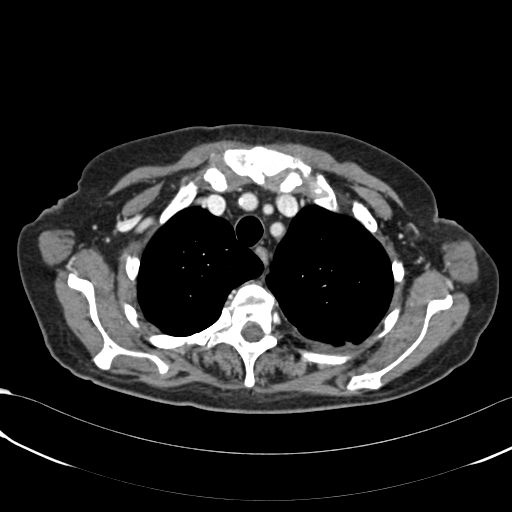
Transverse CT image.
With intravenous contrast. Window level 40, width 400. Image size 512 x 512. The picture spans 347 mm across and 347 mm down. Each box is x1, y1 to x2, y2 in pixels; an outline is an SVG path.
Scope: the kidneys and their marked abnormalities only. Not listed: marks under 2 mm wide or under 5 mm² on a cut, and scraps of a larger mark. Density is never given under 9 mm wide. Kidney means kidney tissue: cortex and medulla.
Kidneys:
This slice is about 18 cm above the level of the kidneys and shows no kidney.